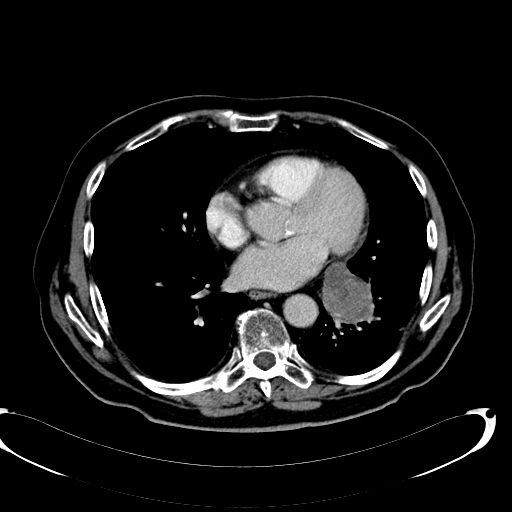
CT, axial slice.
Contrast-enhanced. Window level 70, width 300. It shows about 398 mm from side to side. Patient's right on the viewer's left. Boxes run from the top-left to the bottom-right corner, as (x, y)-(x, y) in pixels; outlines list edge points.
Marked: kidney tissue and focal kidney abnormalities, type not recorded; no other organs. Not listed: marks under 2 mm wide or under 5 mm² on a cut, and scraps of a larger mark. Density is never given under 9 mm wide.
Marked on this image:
No kidney is on this slice, which lies roughly 11 cm above the level of the kidneys.